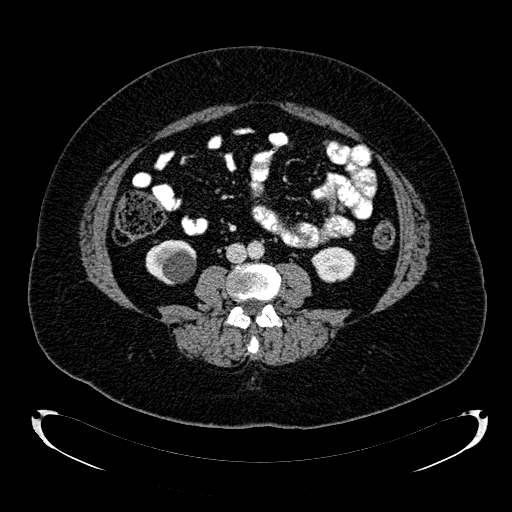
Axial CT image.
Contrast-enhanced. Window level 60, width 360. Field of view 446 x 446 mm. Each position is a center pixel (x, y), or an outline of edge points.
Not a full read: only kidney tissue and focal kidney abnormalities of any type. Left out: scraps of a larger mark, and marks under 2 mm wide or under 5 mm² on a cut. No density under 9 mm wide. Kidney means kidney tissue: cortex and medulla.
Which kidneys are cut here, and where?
Right kidney tissue: outline (169, 240) (179, 240) (186, 243) (193, 249) (196, 257) (195, 258) (186, 251) (182, 249) (170, 256) (163, 263) (164, 275) (168, 279) (171, 280) (173, 284) (170, 284) (152, 274) (146, 266) (146, 257) (148, 253) (155, 247) (161, 245) (164, 241), cut through its lower pole. Left kidney tissue: outline (332, 247) (339, 247) (348, 250) (350, 253) (354, 255) (356, 259) (356, 265) (354, 272) (347, 279) (327, 282) (319, 277) (315, 266) (312, 264) (312, 257) (316, 255) (320, 250); the slice crosses its lower pole.
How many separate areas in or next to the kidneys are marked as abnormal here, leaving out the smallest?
One.
- The right kidney has a focal lesion of 30 mm, posteromedial part, at center (179, 266); mean about 15 HU, close to water in density.
The left kidney shows no marked focal lesion here.